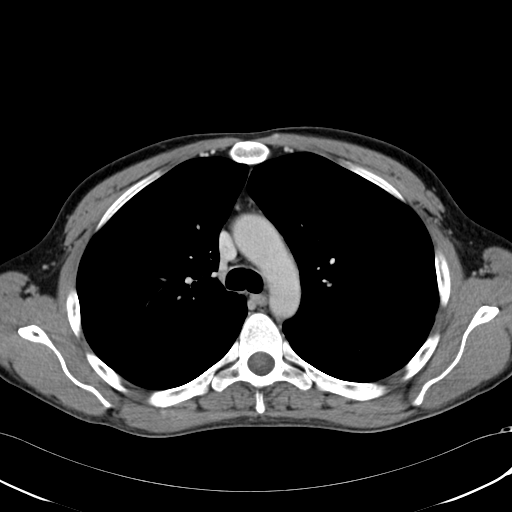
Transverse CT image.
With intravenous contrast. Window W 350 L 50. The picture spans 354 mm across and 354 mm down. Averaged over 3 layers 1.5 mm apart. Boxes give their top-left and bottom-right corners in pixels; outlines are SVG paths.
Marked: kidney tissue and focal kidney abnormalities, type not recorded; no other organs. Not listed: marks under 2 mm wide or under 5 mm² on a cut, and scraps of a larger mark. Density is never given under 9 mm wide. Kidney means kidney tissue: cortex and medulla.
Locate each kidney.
This slice is about 21 cm above the level of the kidneys and shows no kidney.
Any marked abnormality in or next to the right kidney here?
No.
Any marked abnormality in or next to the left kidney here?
No.